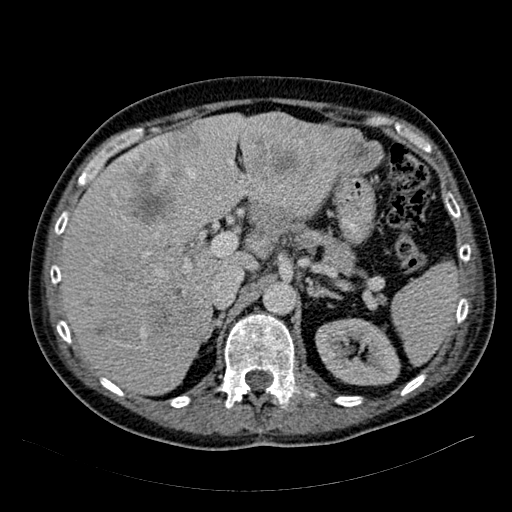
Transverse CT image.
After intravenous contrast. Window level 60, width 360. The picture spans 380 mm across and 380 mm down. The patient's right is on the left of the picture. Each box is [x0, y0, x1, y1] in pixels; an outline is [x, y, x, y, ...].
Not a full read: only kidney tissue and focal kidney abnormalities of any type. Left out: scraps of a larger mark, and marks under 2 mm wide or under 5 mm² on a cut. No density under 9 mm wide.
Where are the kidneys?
No right kidney on this image. Left kidney [313, 316, 401, 387].
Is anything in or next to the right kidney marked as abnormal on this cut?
No.
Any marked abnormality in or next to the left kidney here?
No. No focal abnormality is marked in the left kidney on this image.